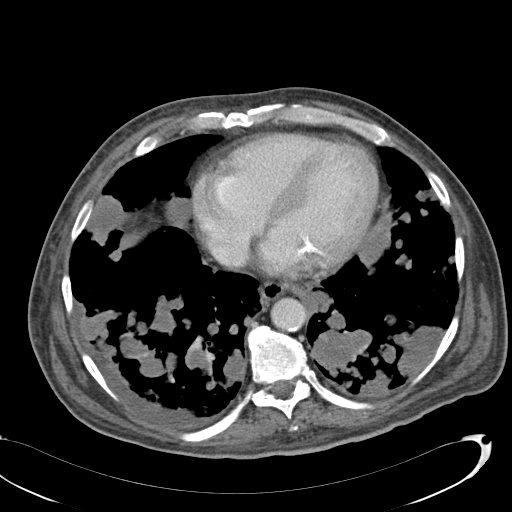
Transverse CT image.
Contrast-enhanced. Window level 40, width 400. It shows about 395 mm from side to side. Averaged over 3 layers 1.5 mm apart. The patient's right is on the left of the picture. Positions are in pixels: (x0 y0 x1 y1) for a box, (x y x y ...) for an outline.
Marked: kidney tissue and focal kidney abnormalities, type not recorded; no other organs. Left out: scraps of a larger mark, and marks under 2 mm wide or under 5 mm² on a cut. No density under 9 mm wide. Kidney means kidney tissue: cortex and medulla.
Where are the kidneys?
This slice is roughly 6 cm above the level of the kidneys and shows no kidney.
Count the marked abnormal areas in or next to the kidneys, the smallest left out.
None.